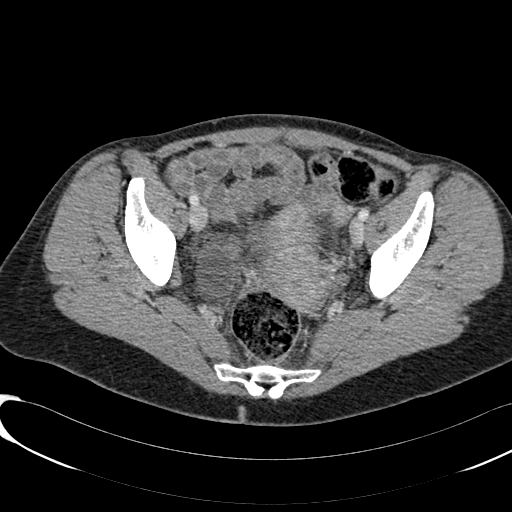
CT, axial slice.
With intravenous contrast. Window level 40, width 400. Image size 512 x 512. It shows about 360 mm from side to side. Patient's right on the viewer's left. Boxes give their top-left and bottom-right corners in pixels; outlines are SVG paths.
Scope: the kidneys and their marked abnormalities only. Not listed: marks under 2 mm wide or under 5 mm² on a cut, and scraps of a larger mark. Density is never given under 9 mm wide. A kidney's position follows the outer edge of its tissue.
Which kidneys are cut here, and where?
This slice is roughly 12 cm below the level of the kidneys and shows no kidney.
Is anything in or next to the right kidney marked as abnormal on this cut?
No.
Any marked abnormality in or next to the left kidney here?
No.